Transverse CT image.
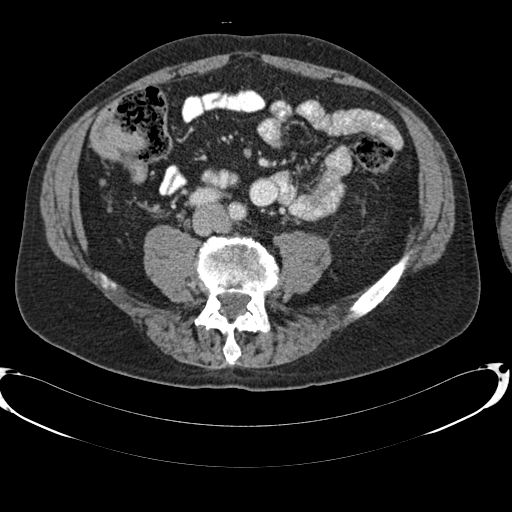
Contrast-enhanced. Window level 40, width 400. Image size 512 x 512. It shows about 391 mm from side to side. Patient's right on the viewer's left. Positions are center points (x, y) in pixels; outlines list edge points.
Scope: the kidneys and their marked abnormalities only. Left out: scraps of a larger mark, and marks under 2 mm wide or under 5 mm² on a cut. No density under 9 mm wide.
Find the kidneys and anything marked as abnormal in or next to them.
The slice lies below the level of the kidneys, by less than 3 cm; no kidney tissue is cut.